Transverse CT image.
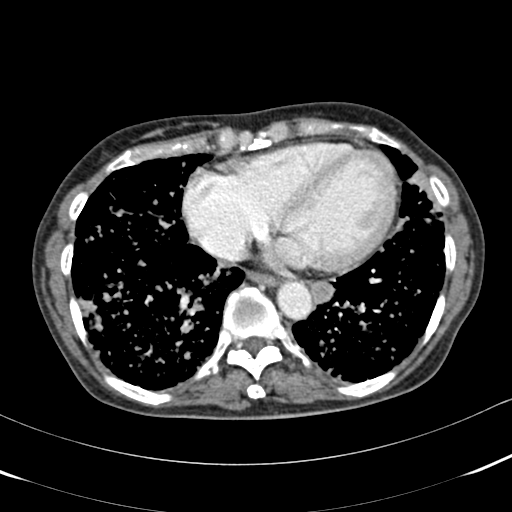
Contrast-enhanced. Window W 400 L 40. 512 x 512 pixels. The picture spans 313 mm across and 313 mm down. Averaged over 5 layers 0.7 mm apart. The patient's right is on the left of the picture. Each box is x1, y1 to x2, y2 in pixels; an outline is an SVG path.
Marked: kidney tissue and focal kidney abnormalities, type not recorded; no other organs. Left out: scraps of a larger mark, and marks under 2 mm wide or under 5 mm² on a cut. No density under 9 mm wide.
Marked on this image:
The slice lies above the level of the kidneys, by about 6 cm; no kidney tissue is cut.